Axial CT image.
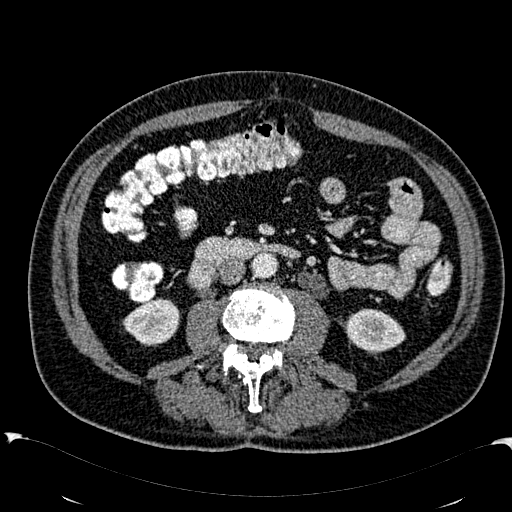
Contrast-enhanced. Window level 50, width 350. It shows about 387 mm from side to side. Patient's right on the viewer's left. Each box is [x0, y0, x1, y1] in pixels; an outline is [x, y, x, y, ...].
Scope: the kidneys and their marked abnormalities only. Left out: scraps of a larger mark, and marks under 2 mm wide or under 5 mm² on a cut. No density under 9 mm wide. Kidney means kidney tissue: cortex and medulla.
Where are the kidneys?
Right kidney tissue: [122, 298, 181, 346], at the level of its lower pole. Left kidney tissue: [343, 306, 407, 354], cut through its lower pole.
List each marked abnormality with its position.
No lesion is recorded in either kidney on this cut.